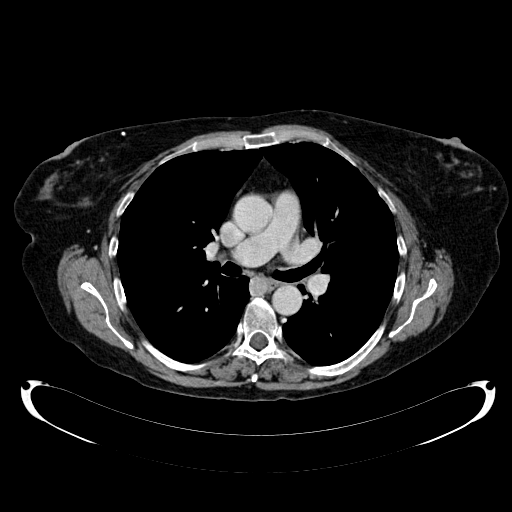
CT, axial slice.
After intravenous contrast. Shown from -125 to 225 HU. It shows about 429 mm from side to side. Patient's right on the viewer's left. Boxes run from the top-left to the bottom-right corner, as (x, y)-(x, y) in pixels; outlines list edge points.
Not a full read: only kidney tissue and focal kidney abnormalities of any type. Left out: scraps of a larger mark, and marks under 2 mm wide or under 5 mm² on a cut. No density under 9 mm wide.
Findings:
The slice lies above the level of the kidney, by roughly 14 cm; no kidney tissue is cut.